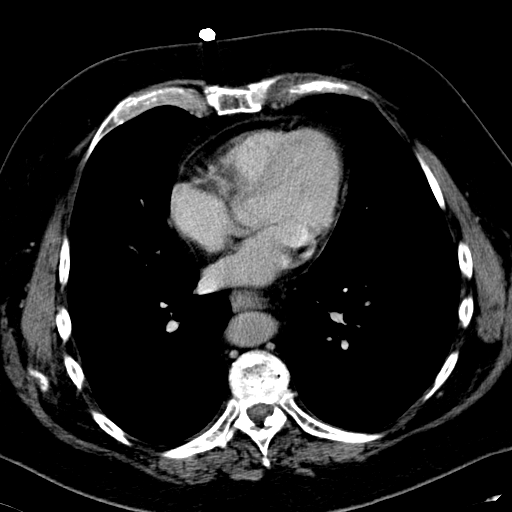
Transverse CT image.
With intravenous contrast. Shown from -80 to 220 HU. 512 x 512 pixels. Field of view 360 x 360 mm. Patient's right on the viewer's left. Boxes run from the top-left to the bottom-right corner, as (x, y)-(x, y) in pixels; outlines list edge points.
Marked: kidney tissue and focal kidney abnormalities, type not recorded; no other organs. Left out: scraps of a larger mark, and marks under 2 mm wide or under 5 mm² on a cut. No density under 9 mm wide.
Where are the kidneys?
This slice is about 11 cm above the level of the kidneys and shows no kidney.
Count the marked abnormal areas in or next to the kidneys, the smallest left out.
None.